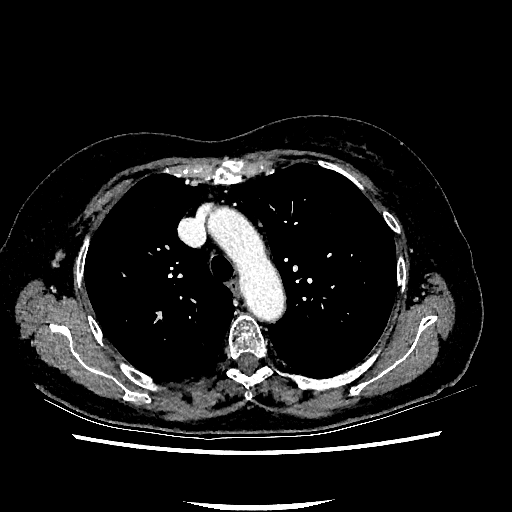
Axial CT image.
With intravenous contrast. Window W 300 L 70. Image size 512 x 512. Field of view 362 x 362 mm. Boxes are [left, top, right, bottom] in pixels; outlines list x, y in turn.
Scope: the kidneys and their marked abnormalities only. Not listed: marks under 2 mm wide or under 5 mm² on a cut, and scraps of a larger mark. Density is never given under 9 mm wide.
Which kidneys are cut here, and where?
No kidney is on this slice, which lies roughly 19 cm above the level of the kidneys.
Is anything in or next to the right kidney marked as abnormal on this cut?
No.
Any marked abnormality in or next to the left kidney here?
No.